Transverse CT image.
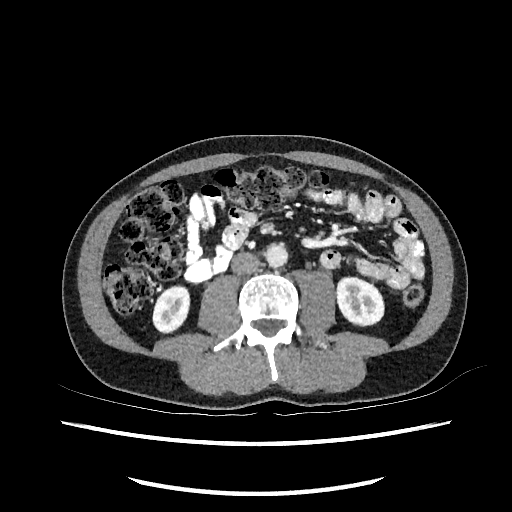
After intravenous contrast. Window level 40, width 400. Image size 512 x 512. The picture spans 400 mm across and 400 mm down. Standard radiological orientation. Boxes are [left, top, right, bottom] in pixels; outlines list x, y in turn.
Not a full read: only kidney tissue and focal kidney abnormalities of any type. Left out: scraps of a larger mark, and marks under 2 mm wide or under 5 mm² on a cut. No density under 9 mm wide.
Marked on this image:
Right kidney tissue: [152, 285, 192, 335], at the level of its lower pole. Left kidney tissue: [334, 275, 386, 328]; the slice crosses its lower pole.
No focal abnormality is marked in either kidney on this image.